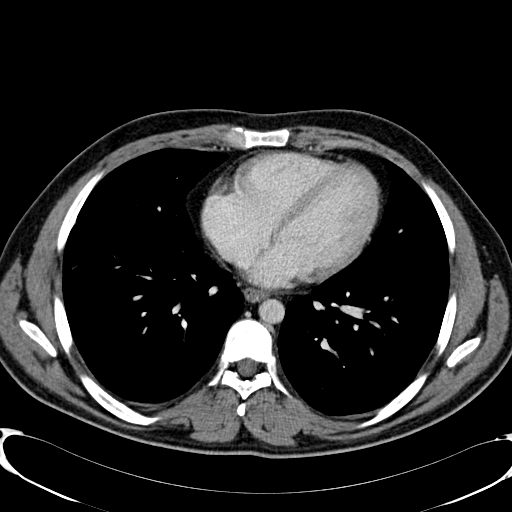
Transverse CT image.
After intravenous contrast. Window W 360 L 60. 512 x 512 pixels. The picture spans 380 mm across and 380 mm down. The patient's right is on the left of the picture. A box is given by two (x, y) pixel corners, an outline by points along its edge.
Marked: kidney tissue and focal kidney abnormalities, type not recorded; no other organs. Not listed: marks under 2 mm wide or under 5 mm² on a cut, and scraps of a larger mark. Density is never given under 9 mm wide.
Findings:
This slice is roughly 9 cm above the level of the kidneys and shows no kidney.